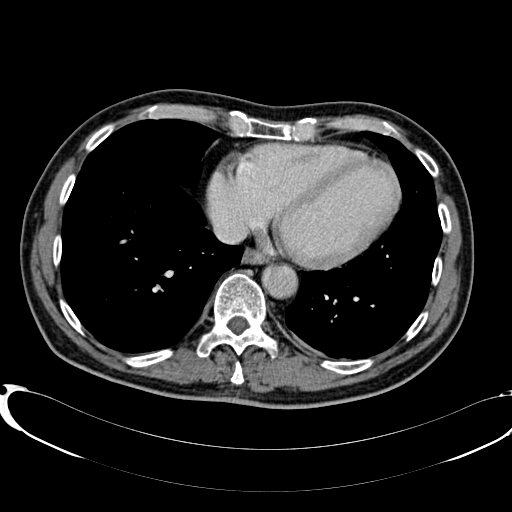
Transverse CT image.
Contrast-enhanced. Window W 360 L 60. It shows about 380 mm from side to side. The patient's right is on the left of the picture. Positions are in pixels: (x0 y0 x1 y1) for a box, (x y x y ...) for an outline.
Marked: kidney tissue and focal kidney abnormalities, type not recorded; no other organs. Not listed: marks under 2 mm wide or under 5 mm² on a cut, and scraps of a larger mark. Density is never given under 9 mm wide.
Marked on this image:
No kidney is on this slice, which lies about 12 cm above the level of the kidney.